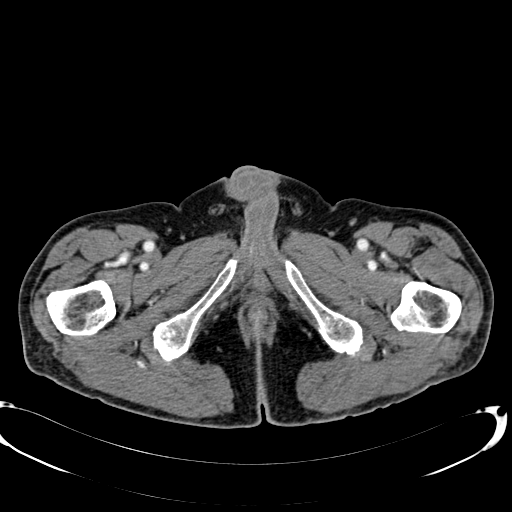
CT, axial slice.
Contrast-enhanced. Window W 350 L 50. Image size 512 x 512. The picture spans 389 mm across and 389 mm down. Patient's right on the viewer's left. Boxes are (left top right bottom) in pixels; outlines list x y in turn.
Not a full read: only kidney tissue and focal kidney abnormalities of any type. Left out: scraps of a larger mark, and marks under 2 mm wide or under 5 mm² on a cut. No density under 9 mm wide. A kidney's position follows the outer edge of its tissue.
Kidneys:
This slice is roughly 23 cm below the level of the kidney and shows no kidney.